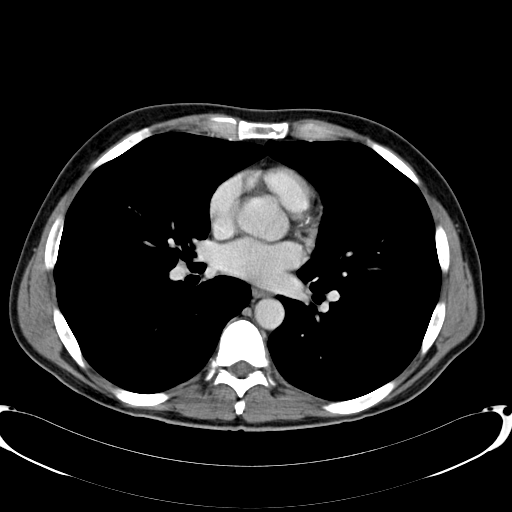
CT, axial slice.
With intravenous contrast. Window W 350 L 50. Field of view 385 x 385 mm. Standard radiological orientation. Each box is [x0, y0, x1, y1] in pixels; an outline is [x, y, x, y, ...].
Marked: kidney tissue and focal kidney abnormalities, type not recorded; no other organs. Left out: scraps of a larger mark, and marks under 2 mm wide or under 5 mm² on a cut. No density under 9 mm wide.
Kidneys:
The slice lies above the level of the kidneys, by about 14 cm; no kidney tissue is cut.